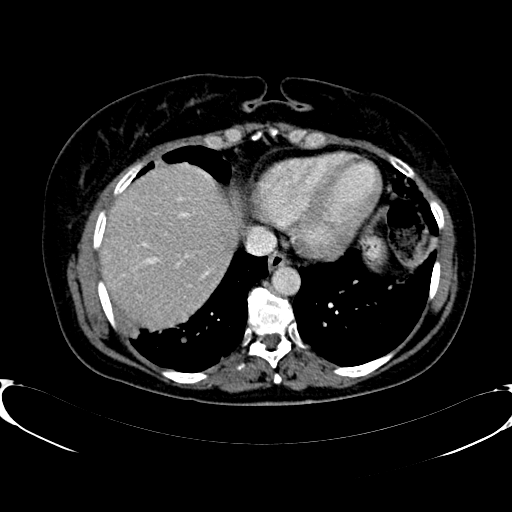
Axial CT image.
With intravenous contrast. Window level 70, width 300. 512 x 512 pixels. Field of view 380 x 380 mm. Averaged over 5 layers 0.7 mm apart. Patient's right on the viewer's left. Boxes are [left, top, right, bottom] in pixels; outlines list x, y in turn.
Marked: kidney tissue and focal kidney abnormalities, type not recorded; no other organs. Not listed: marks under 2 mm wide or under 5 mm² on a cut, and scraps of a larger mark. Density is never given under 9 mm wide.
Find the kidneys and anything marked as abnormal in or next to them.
The slice lies above the level of the kidneys, by roughly 4 cm; no kidney tissue is cut.